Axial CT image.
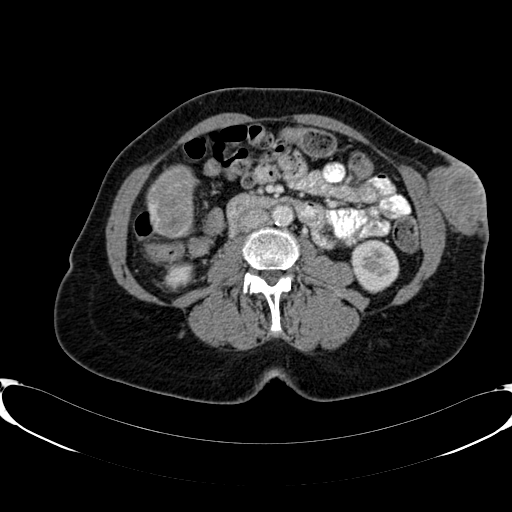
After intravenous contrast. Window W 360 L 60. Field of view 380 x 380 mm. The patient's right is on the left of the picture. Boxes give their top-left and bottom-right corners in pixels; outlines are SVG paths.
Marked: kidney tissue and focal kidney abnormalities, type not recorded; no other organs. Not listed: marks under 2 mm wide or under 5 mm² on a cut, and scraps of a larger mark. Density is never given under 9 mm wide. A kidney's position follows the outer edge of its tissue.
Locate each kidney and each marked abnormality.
Right kidney tissue: x1=164 y1=262 x2=195 y2=290, cut through its lower third. Left kidney tissue: x1=350 y1=238 x2=401 y2=294, cut through its lower third.
No focal abnormality is marked in either kidney on this image.